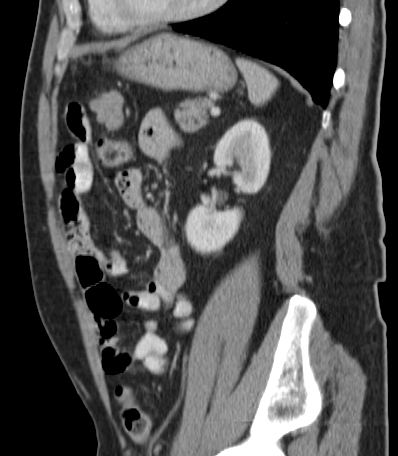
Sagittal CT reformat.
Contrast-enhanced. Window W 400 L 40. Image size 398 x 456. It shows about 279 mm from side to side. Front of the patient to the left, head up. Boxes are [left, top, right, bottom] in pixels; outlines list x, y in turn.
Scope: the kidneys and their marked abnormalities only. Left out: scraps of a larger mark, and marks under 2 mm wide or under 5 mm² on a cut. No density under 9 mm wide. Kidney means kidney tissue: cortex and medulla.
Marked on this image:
Left kidney tissue: in two parts, outline [201, 203, 206, 203, 214, 208, 216, 212, 223, 212, 228, 209, 237, 209, 241, 213, 241, 219, 236, 233, 220, 250, 214, 251, 212, 253, 202, 253, 200, 251, 197, 251, 187, 240, 187, 235, 185, 231, 190, 212, 194, 207] and outline [241, 120, 256, 120, 264, 129, 269, 139, 269, 172, 263, 186, 253, 195, 244, 195, 241, 191, 236, 190, 233, 181, 233, 174, 239, 168, 236, 164, 233, 166, 214, 164, 214, 152, 217, 144, 224, 135].
No abnormality is recorded in the left kidney on this cut.